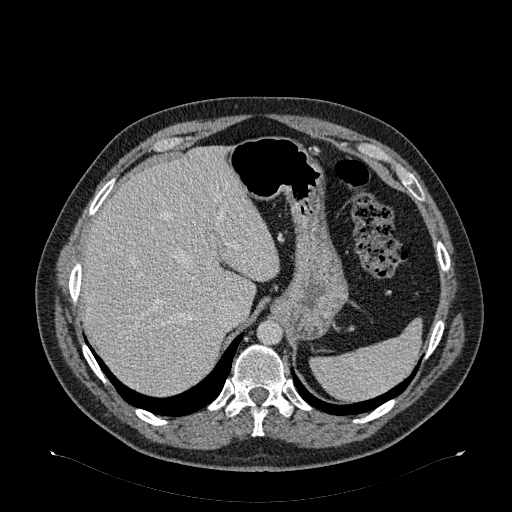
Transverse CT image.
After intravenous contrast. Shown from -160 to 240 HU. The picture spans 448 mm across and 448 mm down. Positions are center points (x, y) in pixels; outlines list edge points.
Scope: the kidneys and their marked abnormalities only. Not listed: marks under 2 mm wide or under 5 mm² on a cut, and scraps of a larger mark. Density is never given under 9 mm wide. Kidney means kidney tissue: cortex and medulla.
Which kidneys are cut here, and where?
This slice is roughly 3 cm above the level of the kidneys and shows no kidney.
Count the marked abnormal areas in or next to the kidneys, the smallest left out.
None.